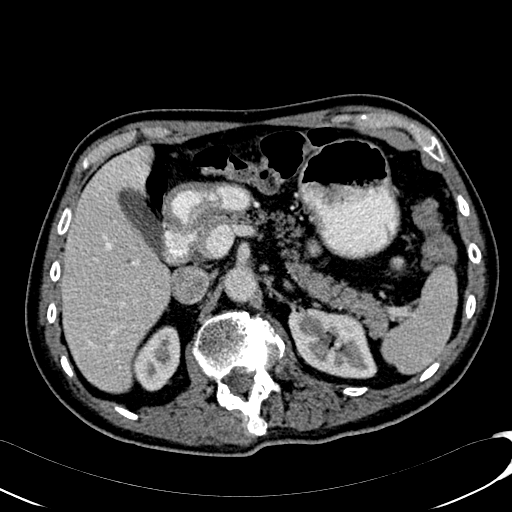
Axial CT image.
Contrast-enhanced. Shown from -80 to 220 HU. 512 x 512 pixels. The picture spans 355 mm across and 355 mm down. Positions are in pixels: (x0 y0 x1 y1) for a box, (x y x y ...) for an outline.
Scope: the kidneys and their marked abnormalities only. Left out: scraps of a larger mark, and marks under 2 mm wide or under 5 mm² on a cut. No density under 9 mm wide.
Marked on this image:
Right kidney tissue: outline (163 329 174 329 178 340 179 338 179 364 163 384 156 390 151 390 141 385 140 380 135 371 135 361 137 355 142 348 157 333), cut through its upper pole. Left kidney tissue: outline (311 310 321 312 327 316 333 315 344 318 352 318 362 326 367 347 375 361 374 375 370 377 339 376 311 366 302 358 294 342 294 338 289 324 289 317 297 312 305 313).
No focal abnormality is recorded in either kidney on this cut.